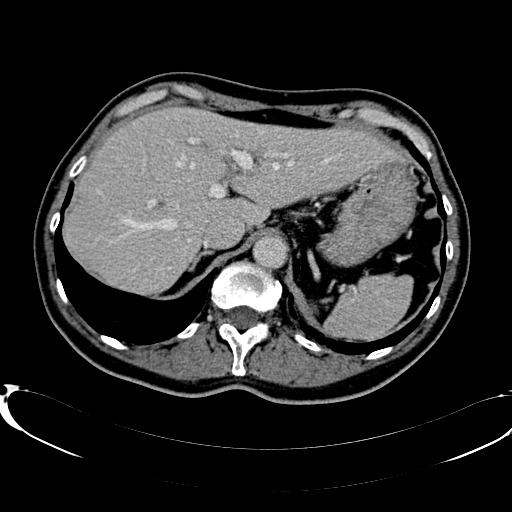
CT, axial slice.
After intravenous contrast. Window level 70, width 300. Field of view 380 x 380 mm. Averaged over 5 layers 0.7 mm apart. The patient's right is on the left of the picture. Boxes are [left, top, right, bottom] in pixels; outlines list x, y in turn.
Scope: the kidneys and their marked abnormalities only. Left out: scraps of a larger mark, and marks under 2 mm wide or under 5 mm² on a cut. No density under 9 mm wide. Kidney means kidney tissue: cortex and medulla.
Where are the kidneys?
The slice lies above the level of the kidney, by roughly 5 cm; no kidney tissue is cut.
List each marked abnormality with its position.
None.